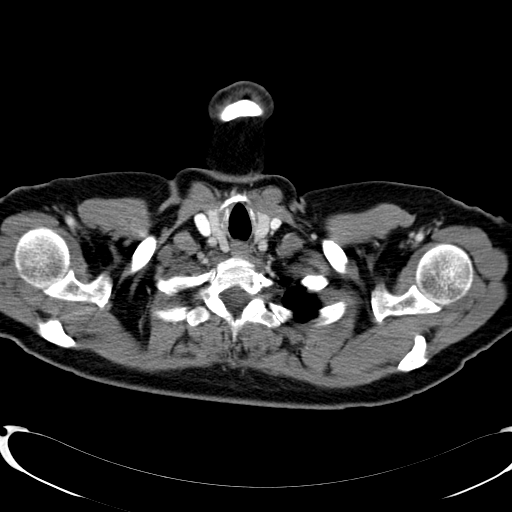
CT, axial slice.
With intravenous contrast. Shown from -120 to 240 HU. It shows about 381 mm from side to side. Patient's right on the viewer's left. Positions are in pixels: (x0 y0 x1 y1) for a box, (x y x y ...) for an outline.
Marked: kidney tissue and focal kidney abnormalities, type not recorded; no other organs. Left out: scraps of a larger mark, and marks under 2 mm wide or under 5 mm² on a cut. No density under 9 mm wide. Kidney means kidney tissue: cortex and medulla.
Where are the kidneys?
This slice is about 26 cm above the level of the kidneys and shows no kidney.
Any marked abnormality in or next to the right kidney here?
No.
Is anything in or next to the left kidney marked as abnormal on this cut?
No.